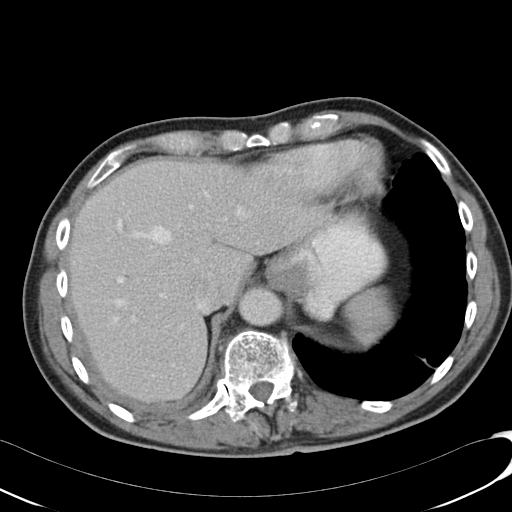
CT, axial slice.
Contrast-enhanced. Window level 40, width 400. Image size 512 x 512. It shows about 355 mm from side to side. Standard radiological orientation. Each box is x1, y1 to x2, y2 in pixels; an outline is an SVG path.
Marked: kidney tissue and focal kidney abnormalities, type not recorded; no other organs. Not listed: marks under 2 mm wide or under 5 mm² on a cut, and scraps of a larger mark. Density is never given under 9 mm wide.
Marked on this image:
No kidney is on this slice, which lies roughly 3 cm above the level of the kidneys.